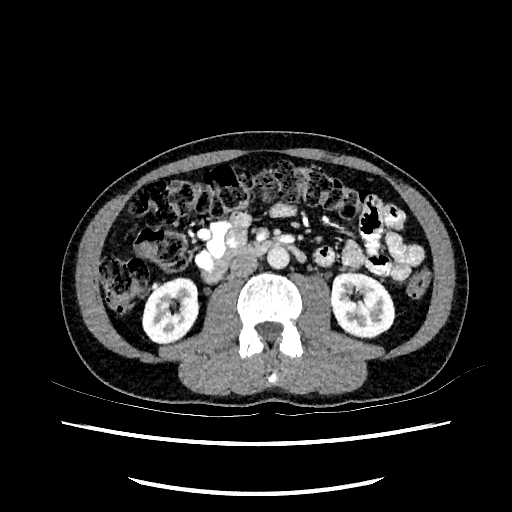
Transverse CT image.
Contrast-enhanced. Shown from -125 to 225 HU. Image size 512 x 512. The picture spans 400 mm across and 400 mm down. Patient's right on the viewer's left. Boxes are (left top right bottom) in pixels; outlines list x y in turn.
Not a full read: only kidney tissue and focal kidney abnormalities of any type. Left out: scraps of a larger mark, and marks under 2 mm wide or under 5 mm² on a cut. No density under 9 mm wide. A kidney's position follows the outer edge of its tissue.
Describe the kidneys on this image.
The right renal parenchyma is at (142 276 201 345), cut through its lower pole. Left kidney (330 271 396 340), at the level of its lower pole.
No focal abnormality is marked in either kidney on this image.